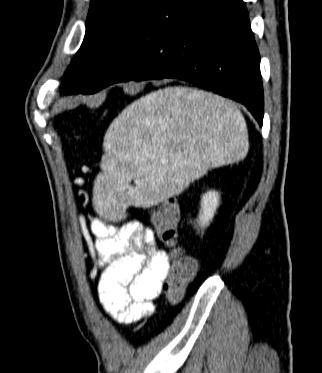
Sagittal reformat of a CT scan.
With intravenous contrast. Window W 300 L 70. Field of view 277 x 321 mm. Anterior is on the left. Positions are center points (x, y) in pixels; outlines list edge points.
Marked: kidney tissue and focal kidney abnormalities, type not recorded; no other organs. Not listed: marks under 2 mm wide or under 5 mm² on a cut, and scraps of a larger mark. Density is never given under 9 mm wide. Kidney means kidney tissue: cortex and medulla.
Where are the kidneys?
Left kidney tissue: outline (207, 190) (217, 190) (220, 192) (221, 202) (217, 215) (214, 217) (211, 225) (201, 232) (197, 228) (197, 216) (199, 210) (200, 197).
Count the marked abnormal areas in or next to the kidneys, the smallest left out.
None.
No focal abnormality is marked in the left kidney on this image.